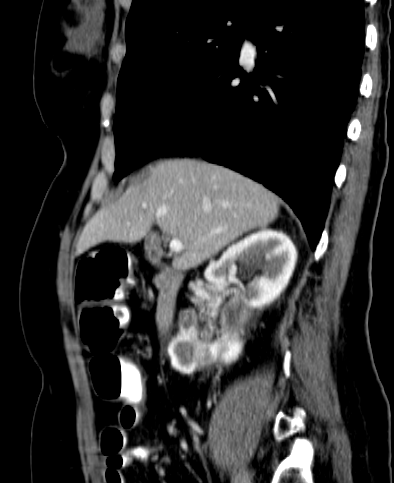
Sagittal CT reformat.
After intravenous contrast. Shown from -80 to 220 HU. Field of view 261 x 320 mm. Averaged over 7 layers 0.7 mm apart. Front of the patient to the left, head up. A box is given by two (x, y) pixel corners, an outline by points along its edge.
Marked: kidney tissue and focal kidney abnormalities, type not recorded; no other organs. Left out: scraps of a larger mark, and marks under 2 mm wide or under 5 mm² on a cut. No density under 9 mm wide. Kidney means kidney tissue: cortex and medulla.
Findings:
Right kidney tissue: in two parts, outline (267, 230) (281, 231) (285, 233) (296, 247) (296, 263) (290, 282) (284, 291) (266, 306) (258, 318) (257, 326) (254, 328) (246, 328) (239, 334) (238, 337) (243, 348) (242, 353) (234, 362) (214, 362) (201, 366) (193, 374) (181, 374) (176, 369) (173, 368) (171, 359) (168, 354) (168, 347) (180, 330) (178, 327) (180, 311) (186, 308) (195, 308) (198, 323) (197, 330) (194, 332) (198, 335) (199, 341) (203, 344) (216, 344) (217, 339) (221, 334) (222, 304) (226, 303) (229, 297) (233, 296) (241, 290) (246, 290) (252, 286) (252, 282) (255, 275) (255, 269) (253, 266) (239, 264) (237, 266) (237, 281) (207, 281) (205, 278) (205, 271) (211, 263) (216, 263) (223, 256) (229, 247) (242, 240) (245, 236) (259, 231) and (206, 292)-(220, 323).